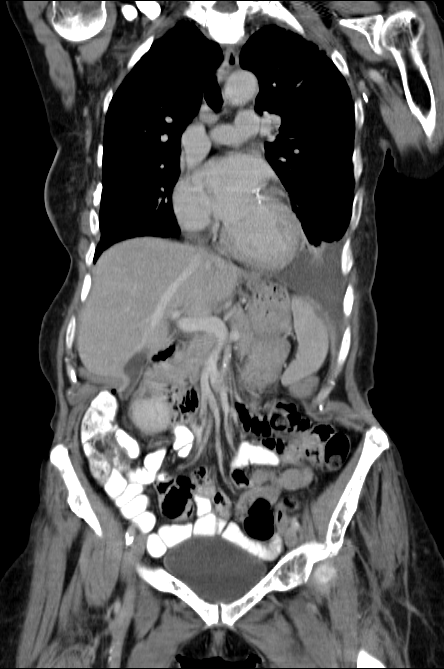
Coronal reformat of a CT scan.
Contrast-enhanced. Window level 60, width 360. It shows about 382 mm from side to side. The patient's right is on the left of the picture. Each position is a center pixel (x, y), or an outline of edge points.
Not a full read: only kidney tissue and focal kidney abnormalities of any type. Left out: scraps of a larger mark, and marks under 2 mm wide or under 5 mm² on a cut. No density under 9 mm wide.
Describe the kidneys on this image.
Right kidney tissue: outline (137, 397) (158, 397) (164, 399) (169, 408) (169, 426) (164, 430) (151, 432) (142, 431) (134, 425) (129, 415) (132, 412) (132, 404). The left kidney is not seen on this cut.
No focal abnormality is marked in the right kidney on this image.